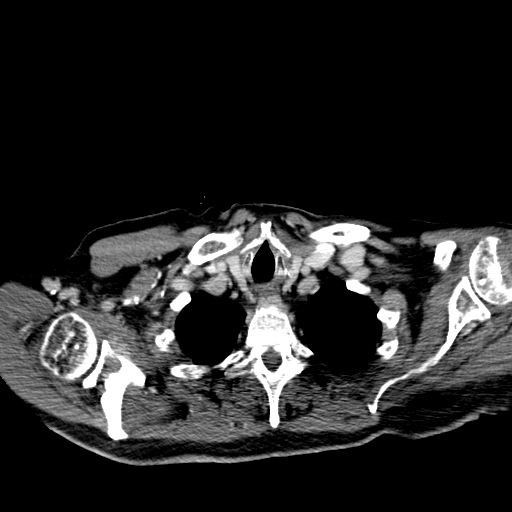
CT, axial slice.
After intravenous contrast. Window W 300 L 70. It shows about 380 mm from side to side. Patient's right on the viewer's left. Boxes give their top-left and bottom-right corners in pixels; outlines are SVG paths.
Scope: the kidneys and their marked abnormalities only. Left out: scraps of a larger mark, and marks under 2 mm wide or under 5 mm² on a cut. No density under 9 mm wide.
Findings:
This slice is about 26 cm above the level of the kidney and shows no kidney.